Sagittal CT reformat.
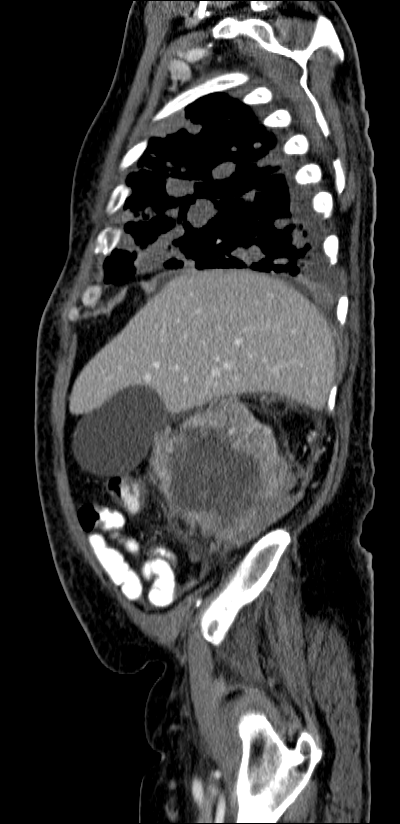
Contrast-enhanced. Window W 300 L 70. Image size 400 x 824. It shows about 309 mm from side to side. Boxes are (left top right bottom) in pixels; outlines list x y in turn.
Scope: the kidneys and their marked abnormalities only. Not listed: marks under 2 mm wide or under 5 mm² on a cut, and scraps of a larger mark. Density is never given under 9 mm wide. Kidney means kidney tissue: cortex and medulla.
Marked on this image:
Right kidney (288 476 308 494).
| Finding | Site and notes | Size | Density | Location |
|---|---|---|---|---|
| focal abnormality, right kidney | - | 123 by 119 mm | attenuation near 40 HU | outline (216 397 239 397 242 402 246 403 250 413 253 414 254 417 262 424 270 428 273 436 277 439 276 442 278 444 278 452 293 453 300 467 298 469 304 471 305 473 303 478 299 478 297 480 297 485 290 491 291 492 304 492 304 495 301 498 301 501 296 507 289 511 287 513 288 515 283 519 280 519 274 523 267 525 266 531 259 533 257 536 251 537 248 544 241 546 234 551 222 550 224 546 214 544 214 541 180 540 198 538 202 534 192 526 183 525 176 521 174 518 167 515 169 509 163 503 165 495 159 492 156 488 160 478 152 471 150 466 151 462 149 459 154 454 152 450 155 446 154 439 161 430 173 430 178 428 182 420 196 412 204 412) |
| focal abnormality, right kidney | on this cut it lies apart from the kidney tissue, which it reaches on other slices | 13 by 5 mm | - | (168 528 187 536) |